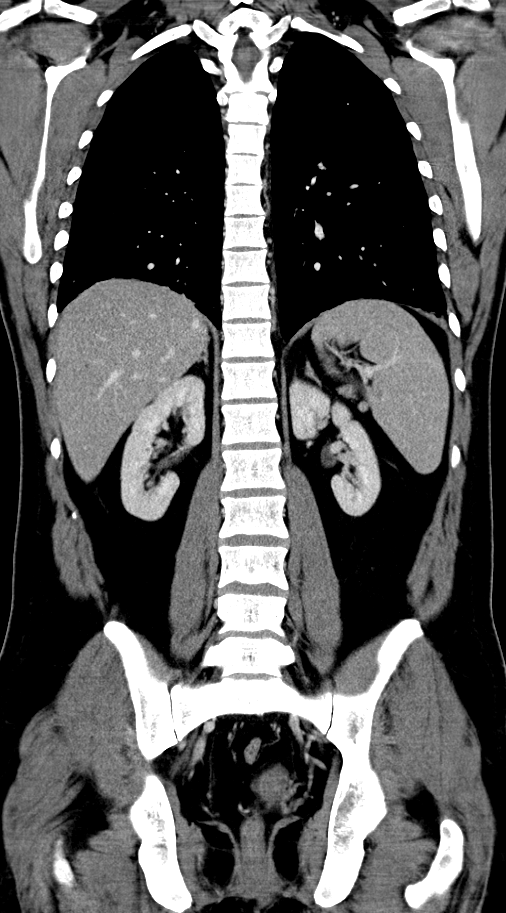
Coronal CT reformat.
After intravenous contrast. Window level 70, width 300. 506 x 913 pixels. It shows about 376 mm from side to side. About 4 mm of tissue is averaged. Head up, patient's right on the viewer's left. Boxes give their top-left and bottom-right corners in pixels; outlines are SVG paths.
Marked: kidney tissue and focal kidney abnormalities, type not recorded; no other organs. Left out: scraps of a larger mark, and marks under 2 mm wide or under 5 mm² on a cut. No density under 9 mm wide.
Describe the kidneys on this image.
Right kidney x1=119 y1=374 x2=207 y2=522. The left renal parenchyma is at x1=288 y1=380 x2=383 y2=518.
No focal lesion is recorded in either kidney on this cut.